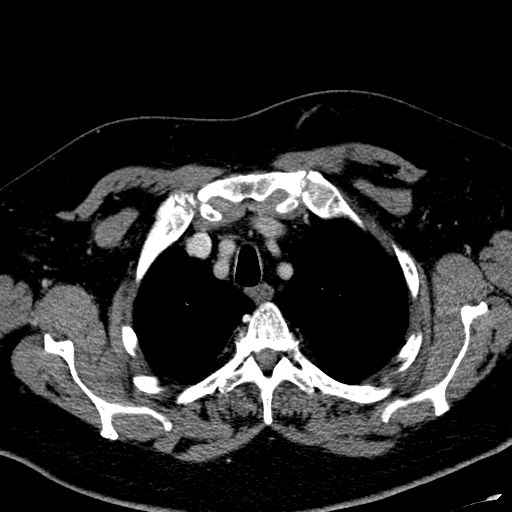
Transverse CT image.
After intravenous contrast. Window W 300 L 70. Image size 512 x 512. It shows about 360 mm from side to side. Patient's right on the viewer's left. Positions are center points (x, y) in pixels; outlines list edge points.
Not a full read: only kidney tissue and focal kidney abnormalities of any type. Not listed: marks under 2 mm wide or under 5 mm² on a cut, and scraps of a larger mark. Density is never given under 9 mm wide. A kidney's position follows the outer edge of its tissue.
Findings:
This slice is about 23 cm above the level of the kidneys and shows no kidney.